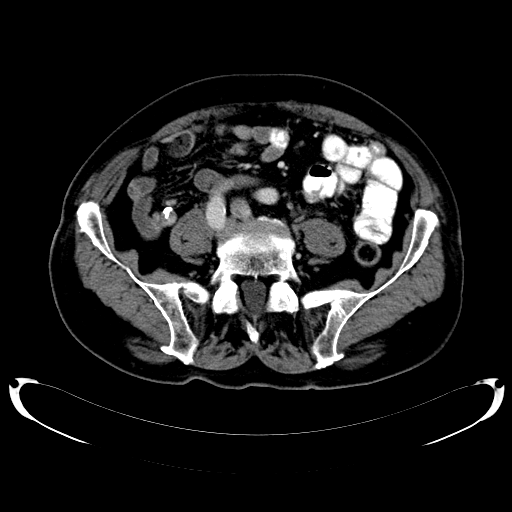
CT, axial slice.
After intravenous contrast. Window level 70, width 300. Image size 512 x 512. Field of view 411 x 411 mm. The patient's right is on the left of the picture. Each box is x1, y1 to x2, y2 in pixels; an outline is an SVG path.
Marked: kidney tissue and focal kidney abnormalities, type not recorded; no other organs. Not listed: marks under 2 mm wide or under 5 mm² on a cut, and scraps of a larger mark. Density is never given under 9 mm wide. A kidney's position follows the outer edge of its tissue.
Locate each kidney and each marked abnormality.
This slice is roughly 3 cm below the level of the kidneys and shows no kidney.